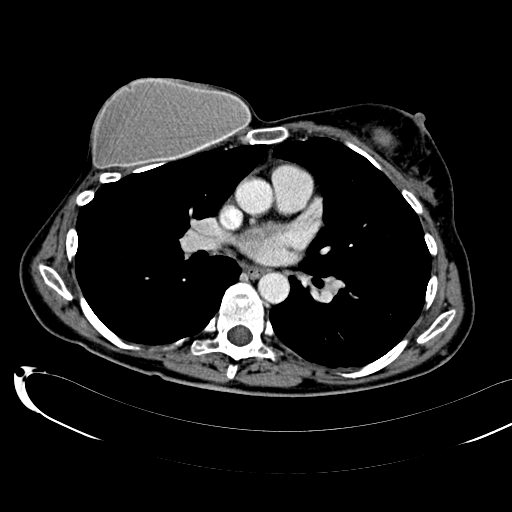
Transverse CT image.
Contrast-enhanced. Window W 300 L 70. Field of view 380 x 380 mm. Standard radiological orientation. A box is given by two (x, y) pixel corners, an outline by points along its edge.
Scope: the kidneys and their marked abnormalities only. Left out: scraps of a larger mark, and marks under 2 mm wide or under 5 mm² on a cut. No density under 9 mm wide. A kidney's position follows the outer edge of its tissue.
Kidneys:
No kidney is on this slice, which lies roughly 11 cm above the level of the kidneys.